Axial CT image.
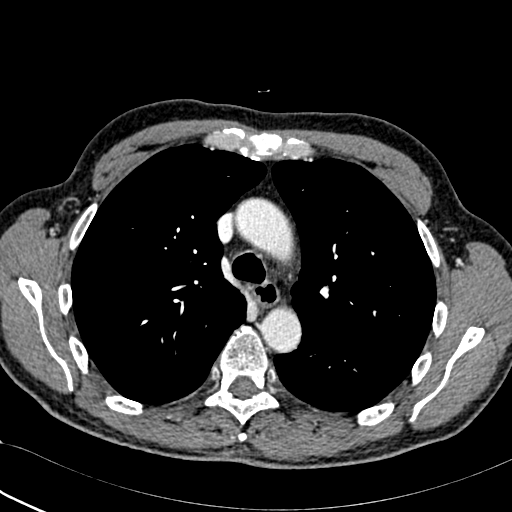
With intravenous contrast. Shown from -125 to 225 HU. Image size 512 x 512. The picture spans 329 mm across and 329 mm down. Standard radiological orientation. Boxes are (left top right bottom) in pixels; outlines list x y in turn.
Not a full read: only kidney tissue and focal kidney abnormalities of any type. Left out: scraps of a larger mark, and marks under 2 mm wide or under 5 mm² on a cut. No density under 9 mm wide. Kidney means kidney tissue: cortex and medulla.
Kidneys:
This slice is about 18 cm above the level of the kidney and shows no kidney.